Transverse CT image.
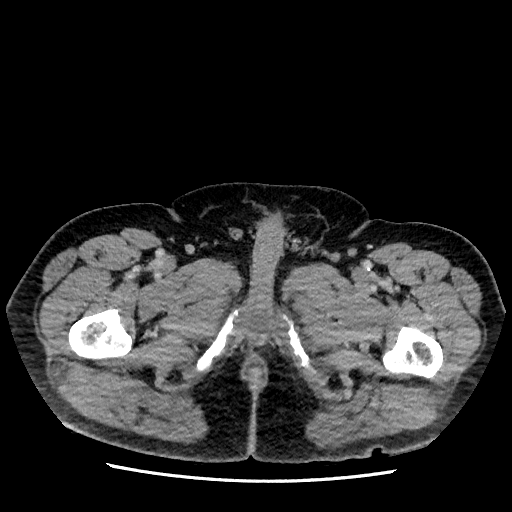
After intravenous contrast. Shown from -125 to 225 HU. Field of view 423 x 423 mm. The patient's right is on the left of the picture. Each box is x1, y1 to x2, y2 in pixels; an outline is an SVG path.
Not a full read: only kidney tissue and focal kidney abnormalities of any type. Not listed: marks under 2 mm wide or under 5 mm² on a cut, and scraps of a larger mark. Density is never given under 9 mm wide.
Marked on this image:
This slice is about 21 cm below the level of the kidneys and shows no kidney.